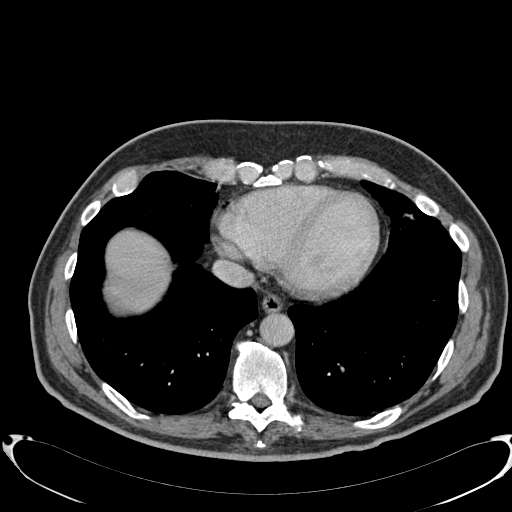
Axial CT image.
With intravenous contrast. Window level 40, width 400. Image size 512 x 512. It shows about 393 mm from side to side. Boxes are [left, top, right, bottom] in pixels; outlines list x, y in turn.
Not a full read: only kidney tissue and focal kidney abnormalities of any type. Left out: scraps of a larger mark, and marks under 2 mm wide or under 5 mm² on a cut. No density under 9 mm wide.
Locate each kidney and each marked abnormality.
This slice is roughly 8 cm above the level of the kidneys and shows no kidney.